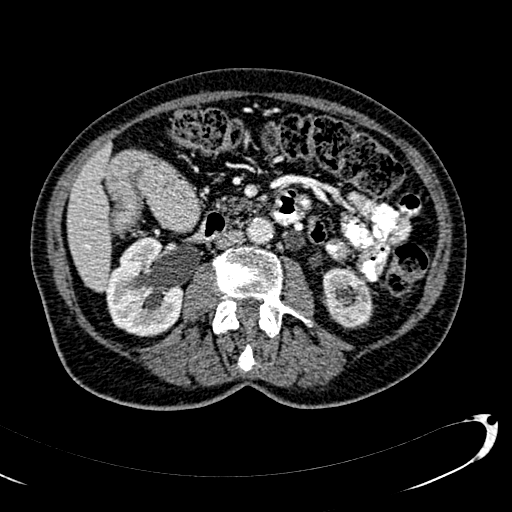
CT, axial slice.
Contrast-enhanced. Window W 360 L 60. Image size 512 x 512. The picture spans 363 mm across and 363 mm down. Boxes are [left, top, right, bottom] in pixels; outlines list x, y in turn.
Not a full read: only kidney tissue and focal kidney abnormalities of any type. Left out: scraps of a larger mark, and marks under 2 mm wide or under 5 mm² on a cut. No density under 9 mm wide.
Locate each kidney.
The right renal parenchyma is at [105, 236, 184, 336]; the slice crosses its middle third. Left kidney tissue: [321, 266, 374, 329], at the level of its lower third.
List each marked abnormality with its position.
No focal abnormality is marked in either kidney on this image.